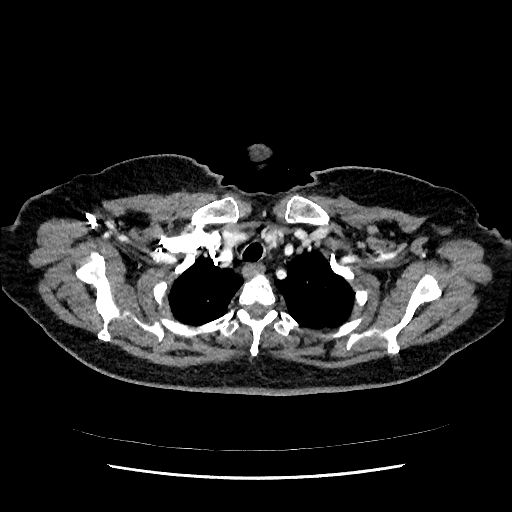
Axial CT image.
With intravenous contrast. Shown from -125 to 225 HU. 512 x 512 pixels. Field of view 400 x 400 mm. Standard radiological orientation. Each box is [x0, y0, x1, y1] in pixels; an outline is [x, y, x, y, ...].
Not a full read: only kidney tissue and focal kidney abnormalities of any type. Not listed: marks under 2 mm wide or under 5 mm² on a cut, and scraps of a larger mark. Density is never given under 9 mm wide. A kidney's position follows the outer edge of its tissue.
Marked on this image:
No kidney is on this slice, which lies about 19 cm above the level of the kidneys.